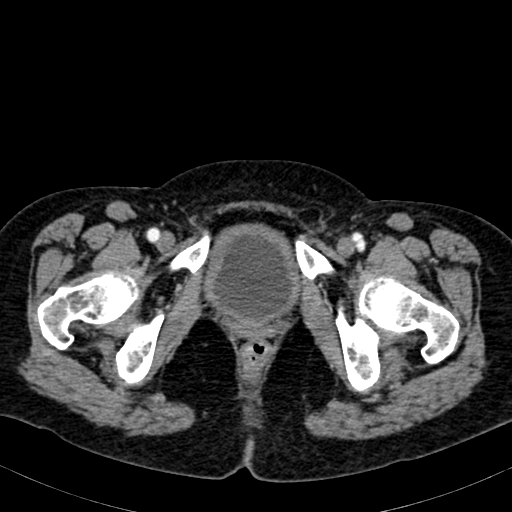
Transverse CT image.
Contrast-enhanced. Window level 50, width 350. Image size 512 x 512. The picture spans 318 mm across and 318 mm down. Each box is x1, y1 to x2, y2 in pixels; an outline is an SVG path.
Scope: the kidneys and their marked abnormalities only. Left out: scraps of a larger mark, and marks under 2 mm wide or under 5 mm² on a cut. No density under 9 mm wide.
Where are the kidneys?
No kidney is on this slice, which lies about 20 cm below the level of the kidneys.
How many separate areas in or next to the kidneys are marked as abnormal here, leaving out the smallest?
None.